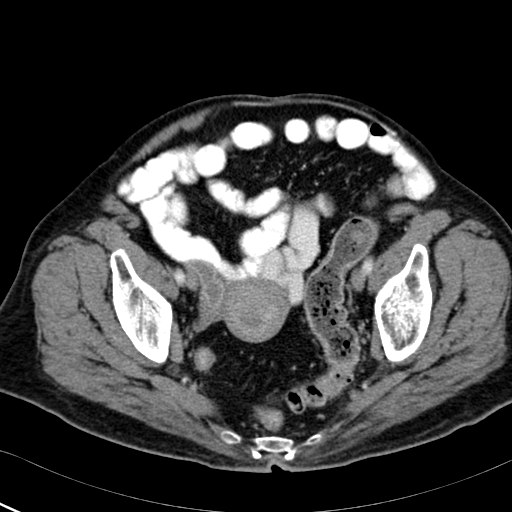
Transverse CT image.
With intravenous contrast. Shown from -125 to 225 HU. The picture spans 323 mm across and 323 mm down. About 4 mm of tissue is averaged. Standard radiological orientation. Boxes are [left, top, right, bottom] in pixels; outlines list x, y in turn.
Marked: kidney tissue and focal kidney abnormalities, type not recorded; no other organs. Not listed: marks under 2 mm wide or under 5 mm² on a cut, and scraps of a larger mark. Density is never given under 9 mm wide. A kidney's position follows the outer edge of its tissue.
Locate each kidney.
The slice lies below the level of the kidneys, by about 12 cm; no kidney tissue is cut.
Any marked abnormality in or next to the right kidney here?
No.
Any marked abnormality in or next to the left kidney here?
No.